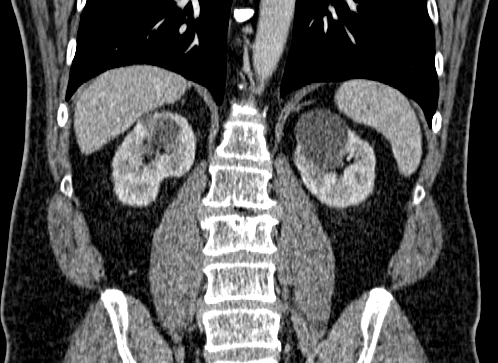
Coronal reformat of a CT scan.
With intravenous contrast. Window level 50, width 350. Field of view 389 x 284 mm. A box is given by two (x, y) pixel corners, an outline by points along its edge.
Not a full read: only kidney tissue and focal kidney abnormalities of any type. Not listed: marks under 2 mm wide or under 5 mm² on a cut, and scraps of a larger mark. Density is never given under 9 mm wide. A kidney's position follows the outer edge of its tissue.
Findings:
Right kidney tissue: outline (156, 113) (173, 113) (186, 119) (194, 134) (195, 157) (190, 169) (184, 175) (181, 177) (169, 177) (164, 179) (160, 183) (156, 197) (151, 204) (143, 209) (137, 209) (135, 207) (128, 205) (118, 196) (116, 180) (113, 175) (113, 163) (124, 140) (129, 135) (138, 121) (142, 124) (153, 129) (150, 135) (155, 137) (153, 140) (154, 142) (173, 142) (176, 139) (182, 131) (176, 121) (171, 117) (156, 117). Left kidney tissue: outline (346, 127) (371, 146) (374, 156) (376, 158) (375, 184) (367, 200) (352, 207) (338, 209) (336, 207) (332, 207) (325, 204) (319, 200) (312, 192) (310, 192) (302, 180) (302, 176) (296, 166) (296, 162) (301, 163) (302, 162) (299, 157) (306, 157) (308, 159) (311, 159) (321, 169) (335, 171) (339, 177) (342, 175) (345, 169) (354, 159) (348, 154) (345, 154) (343, 158) (340, 158) (342, 149) (349, 140) (349, 136).
Right renal abnormality, at (110, 176)-(117, 183); under 5 mm on this cut. 35 x 24 mm abnormality of the right kidney, upper third, outline (147, 111) (164, 113) (157, 113) (155, 115) (157, 117) (172, 117) (177, 121) (179, 126) (182, 129) (182, 132) (180, 136) (176, 139) (175, 142) (153, 142) (154, 138) (150, 135) (154, 130) (149, 129) (144, 125) (142, 125) (139, 121) (140, 115); attenuation near 15 HU, lower than the kidney tissue beside it (about 90 HU). The left kidney has an abnormality of 49 x 48 mm, medial upper third, outline (310, 109) (328, 109) (333, 111) (338, 117) (344, 121) (349, 134) (349, 142) (340, 155) (341, 161) (337, 165) (333, 165) (328, 169) (320, 169) (309, 159) (304, 157) (299, 159) (302, 163) (297, 163) (294, 161) (295, 154) (300, 154) (302, 152) (301, 147) (297, 140) (298, 139) (296, 136) (297, 121) (303, 113); attenuation near 5 HU, hypodense to the adjacent parenchyma (90 HU).